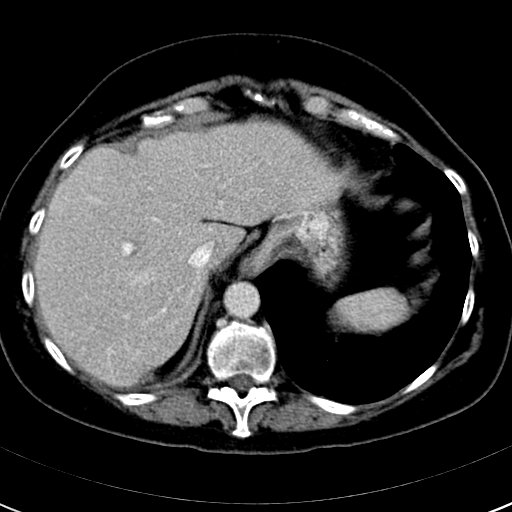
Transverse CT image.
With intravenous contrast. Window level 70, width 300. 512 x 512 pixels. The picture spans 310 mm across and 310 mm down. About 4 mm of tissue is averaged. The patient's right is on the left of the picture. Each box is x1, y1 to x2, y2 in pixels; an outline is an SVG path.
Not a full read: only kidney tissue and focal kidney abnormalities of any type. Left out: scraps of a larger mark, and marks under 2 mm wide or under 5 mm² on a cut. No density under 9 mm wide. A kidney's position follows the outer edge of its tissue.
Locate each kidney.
No kidney is on this slice, which lies about 3 cm above the level of the kidneys.
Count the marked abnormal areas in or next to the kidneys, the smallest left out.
None.